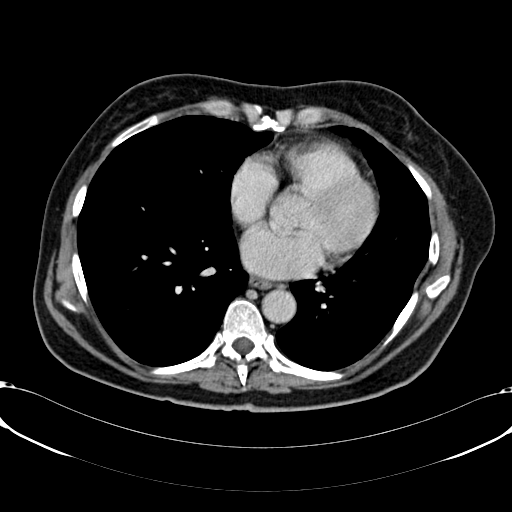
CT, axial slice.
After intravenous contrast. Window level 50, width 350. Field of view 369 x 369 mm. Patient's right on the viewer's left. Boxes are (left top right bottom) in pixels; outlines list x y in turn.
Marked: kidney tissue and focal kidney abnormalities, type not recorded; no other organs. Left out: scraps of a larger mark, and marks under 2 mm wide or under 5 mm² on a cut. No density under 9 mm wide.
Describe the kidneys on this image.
This slice is roughly 9 cm above the level of the kidneys and shows no kidney.